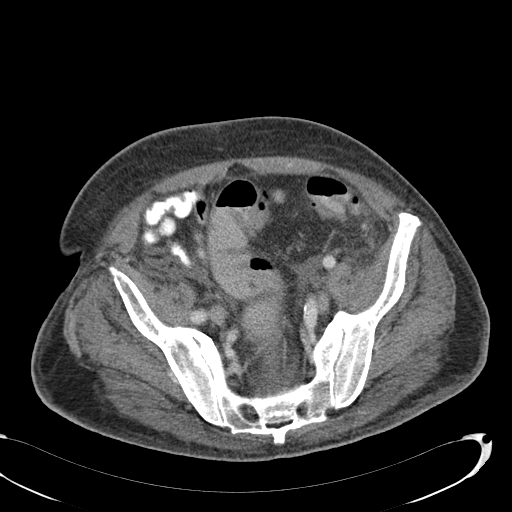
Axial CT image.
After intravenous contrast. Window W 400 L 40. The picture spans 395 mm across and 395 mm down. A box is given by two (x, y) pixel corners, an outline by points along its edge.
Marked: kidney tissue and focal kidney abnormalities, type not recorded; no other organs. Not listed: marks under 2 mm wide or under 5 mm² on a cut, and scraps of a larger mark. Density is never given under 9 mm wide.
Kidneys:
The slice lies below the level of the kidneys, by roughly 6 cm; no kidney tissue is cut.